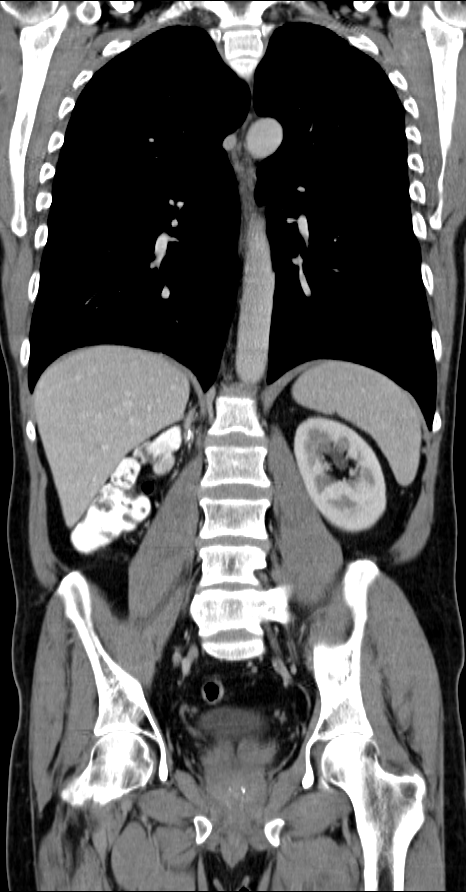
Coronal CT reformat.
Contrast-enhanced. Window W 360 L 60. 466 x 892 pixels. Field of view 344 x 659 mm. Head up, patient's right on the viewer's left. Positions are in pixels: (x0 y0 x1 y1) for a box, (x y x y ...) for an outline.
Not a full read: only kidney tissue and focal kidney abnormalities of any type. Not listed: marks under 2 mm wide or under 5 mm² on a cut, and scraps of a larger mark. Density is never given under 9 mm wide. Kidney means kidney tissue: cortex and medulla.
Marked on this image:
There is no right kidney. The left renal parenchyma is at (292 418 388 534).
The left kidney shows no marked lesion here.